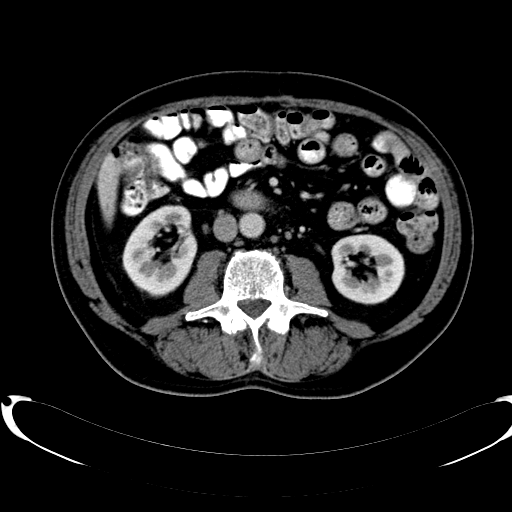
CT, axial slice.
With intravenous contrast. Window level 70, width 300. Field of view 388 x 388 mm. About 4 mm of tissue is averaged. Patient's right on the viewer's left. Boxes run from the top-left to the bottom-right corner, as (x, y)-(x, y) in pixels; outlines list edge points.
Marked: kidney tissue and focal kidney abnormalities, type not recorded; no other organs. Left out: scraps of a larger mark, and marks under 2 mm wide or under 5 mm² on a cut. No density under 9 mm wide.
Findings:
Right kidney (121, 204)-(199, 299), at the level of its mid portion. Left kidney (329, 233)-(406, 306).
No focal abnormality is marked in either kidney on this image.